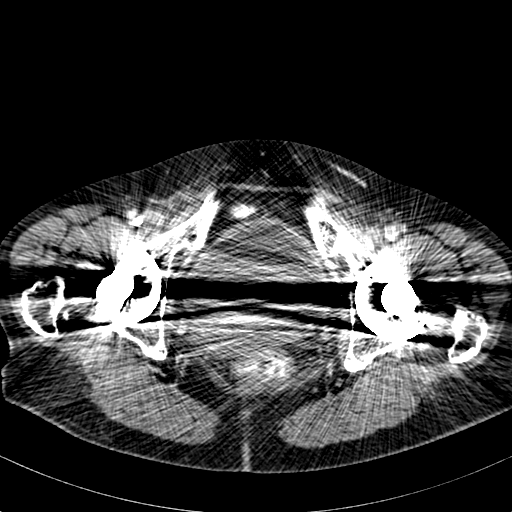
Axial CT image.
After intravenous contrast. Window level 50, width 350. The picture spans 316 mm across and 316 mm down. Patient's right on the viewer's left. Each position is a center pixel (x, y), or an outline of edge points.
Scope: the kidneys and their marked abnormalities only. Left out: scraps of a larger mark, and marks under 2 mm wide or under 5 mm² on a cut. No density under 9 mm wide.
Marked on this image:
No kidney is on this slice, which lies roughly 18 cm below the level of the kidneys.